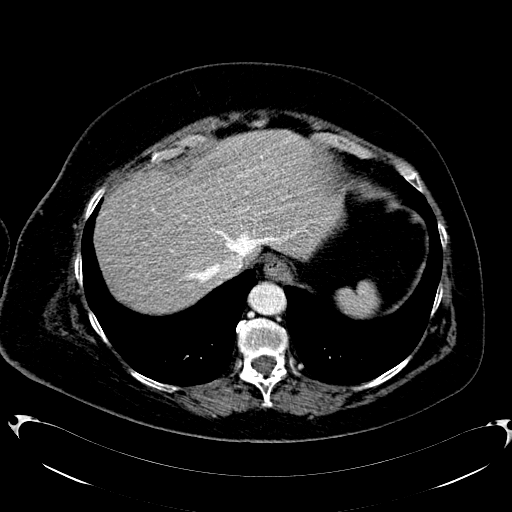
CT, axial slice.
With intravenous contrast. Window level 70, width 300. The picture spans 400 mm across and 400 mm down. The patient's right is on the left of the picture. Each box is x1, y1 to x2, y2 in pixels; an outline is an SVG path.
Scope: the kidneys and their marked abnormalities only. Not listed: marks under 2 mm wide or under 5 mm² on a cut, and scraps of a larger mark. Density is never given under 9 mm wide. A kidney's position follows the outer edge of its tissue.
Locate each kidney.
No kidney is on this slice, which lies roughly 6 cm above the level of the kidneys.
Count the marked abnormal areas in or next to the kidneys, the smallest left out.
None.